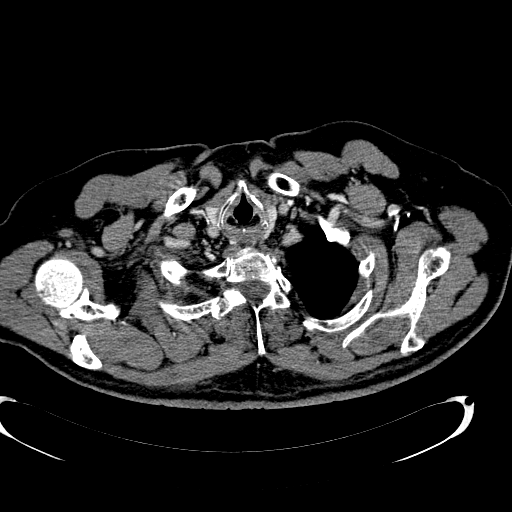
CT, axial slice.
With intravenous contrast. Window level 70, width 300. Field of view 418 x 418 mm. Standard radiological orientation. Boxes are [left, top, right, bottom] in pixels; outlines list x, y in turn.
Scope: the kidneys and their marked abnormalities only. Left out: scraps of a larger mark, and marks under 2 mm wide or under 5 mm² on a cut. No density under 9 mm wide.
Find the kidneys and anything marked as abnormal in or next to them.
This slice is about 26 cm above the level of the kidneys and shows no kidney.